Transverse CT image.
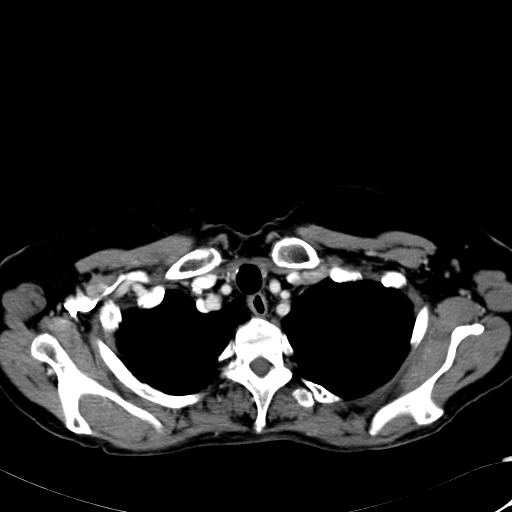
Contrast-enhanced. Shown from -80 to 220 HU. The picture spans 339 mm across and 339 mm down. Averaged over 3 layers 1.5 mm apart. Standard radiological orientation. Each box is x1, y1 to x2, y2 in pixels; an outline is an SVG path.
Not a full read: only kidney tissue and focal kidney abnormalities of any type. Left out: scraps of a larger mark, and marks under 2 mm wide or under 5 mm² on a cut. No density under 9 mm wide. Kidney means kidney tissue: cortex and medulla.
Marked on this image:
No kidney is on this slice, which lies about 25 cm above the level of the kidney.